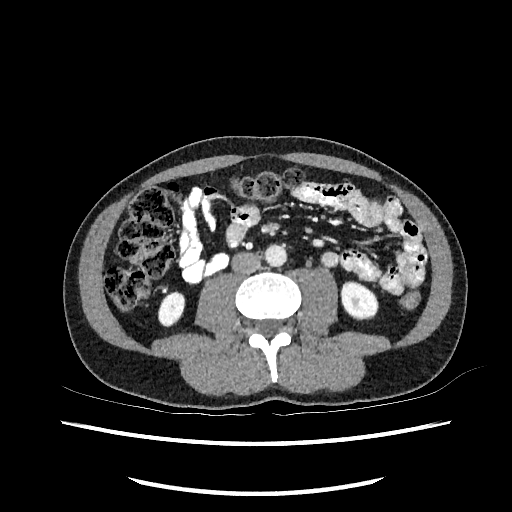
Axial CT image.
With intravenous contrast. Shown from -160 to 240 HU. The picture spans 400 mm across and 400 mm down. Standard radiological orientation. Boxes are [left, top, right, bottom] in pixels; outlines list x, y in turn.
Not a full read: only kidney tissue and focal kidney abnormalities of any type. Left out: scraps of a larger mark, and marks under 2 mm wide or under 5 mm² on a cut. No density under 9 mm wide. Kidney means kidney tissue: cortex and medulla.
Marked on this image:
Right kidney tissue: outline [172, 291, 178, 291, 185, 295, 185, 309, 182, 317, 176, 322, 168, 326, 162, 324, 160, 321, 160, 306, 163, 299]; the slice crosses its lower pole. Left kidney tissue: outline [349, 282, 355, 282, 362, 285, 375, 295, 377, 299, 377, 311, 371, 318, 367, 319, 353, 318, 344, 308, 341, 293, 344, 285], cut through its lower pole.
No lesion is recorded in either kidney on this cut.